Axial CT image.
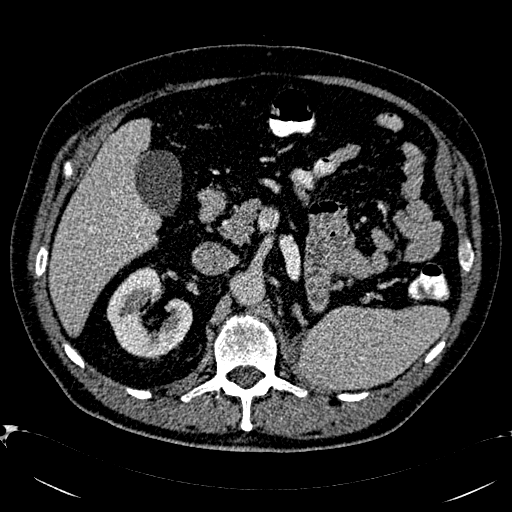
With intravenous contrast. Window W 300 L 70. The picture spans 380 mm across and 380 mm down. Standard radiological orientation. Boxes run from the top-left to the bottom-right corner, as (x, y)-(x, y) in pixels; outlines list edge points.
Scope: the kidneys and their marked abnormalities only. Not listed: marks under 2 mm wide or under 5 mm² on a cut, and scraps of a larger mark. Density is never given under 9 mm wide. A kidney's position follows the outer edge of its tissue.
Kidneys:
Right kidney tissue: (106, 266)-(195, 359). The left renal fossa holds no kidney.
No focal abnormality is marked in the right kidney on this image.